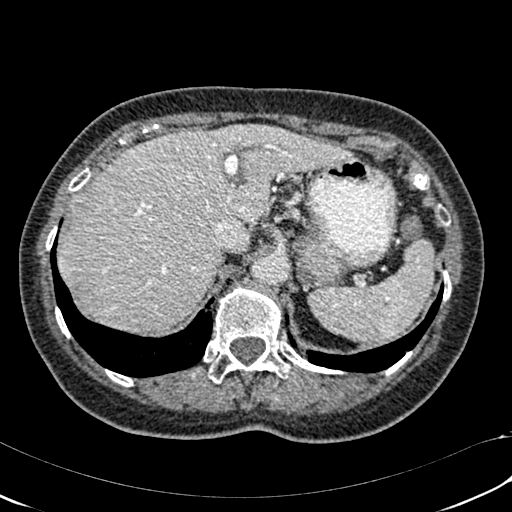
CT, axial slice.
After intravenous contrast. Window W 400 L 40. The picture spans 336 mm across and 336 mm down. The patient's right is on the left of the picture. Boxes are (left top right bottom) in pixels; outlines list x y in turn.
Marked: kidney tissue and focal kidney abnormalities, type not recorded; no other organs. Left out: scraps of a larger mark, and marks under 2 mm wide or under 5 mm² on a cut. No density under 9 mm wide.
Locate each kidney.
No kidney is on this slice, which lies less than 3 cm above the level of the kidneys.
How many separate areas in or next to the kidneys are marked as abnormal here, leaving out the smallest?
None.